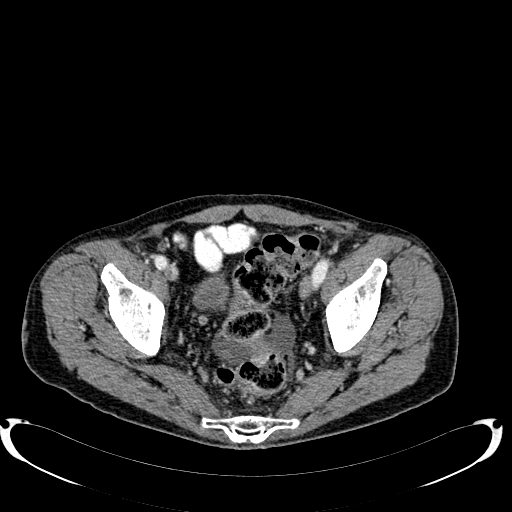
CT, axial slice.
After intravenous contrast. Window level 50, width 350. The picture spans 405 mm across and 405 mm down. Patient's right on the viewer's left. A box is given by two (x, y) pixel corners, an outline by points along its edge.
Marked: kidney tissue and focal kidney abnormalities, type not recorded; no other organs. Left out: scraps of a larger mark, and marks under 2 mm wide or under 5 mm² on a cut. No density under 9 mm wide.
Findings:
This slice is about 11 cm below the level of the kidney and shows no kidney.